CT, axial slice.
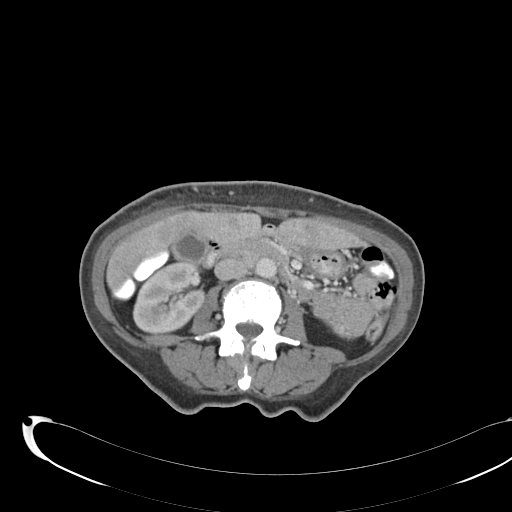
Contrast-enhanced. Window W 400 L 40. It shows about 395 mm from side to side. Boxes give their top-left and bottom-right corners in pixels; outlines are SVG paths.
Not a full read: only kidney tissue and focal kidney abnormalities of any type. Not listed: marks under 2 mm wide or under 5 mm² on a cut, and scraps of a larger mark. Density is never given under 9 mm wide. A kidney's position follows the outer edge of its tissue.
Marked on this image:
The right renal parenchyma is at x1=131 y1=261 x2=206 y2=334, at the level of its interpolar region. The left kidney ends at about this level.
No focal abnormality is marked in the right kidney on this image.